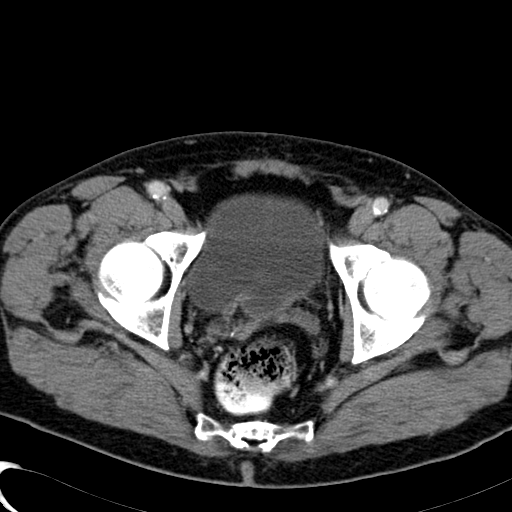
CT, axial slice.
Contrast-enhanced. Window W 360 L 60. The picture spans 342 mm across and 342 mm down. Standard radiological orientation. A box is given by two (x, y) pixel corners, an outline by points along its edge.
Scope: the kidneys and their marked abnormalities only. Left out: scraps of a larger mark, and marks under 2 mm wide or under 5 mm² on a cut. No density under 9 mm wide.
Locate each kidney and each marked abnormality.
The slice lies below the level of the kidneys, by roughly 14 cm; no kidney tissue is cut.